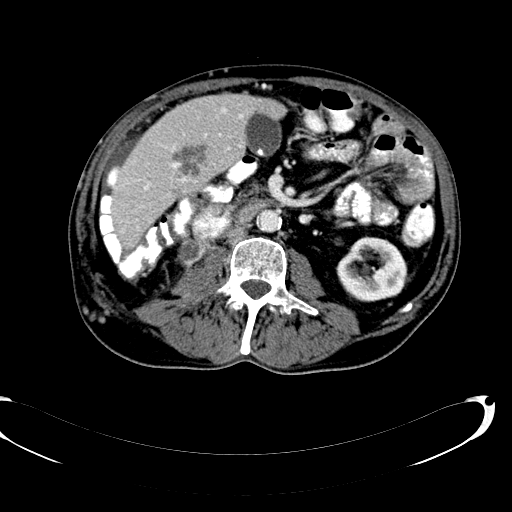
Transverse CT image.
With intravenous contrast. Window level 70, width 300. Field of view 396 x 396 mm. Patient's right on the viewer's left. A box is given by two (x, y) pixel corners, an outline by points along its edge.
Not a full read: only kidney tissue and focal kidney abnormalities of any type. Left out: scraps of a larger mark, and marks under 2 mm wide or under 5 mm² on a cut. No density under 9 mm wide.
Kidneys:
There is no right kidney. Left kidney tissue: outline (366, 237) (387, 240) (400, 251) (406, 265) (406, 279) (401, 292) (398, 293) (396, 296) (386, 297) (385, 299) (372, 301) (357, 299) (355, 296) (353, 296) (351, 293) (345, 290) (343, 284) (340, 282) (339, 275) (337, 274) (337, 265) (343, 259) (343, 257) (348, 254) (350, 248) (354, 245) (354, 243) (357, 240).
No focal abnormality is marked in the left kidney on this image.